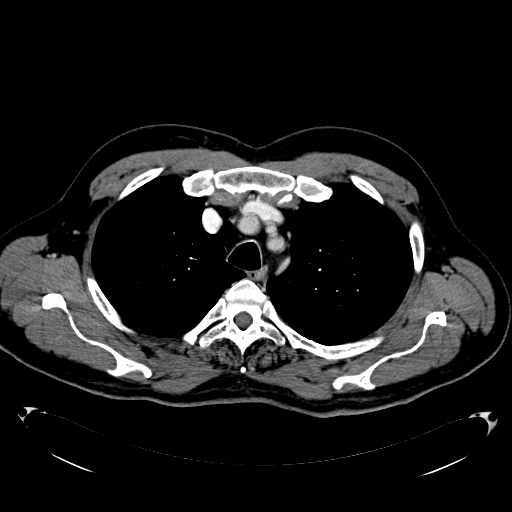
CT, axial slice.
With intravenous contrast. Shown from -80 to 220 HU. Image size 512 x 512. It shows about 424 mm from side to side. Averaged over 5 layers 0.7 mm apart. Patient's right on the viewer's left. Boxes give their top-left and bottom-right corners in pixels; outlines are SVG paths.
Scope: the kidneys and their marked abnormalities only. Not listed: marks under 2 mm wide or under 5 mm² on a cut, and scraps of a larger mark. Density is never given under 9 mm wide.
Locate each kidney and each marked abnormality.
No kidney is on this slice, which lies roughly 22 cm above the level of the kidney.